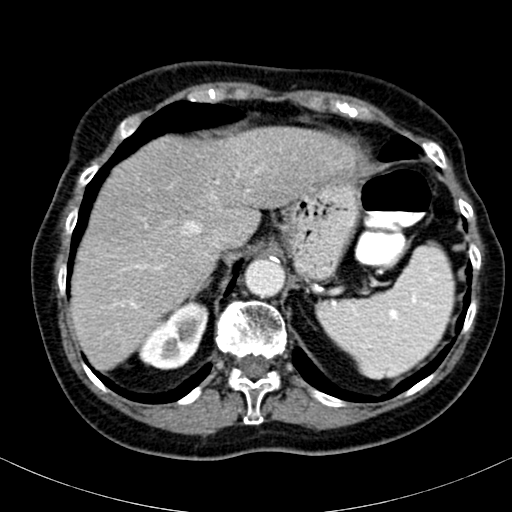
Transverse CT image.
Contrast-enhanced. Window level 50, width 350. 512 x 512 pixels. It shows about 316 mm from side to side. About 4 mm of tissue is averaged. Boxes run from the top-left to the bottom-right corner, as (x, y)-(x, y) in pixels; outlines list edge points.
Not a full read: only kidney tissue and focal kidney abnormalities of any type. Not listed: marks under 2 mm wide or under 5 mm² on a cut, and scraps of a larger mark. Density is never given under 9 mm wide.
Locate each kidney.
Right kidney (139, 303)-(210, 371); the slice crosses its upper third. The left kidney is not seen on this cut.
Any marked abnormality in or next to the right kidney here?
No. The right kidney shows no marked focal abnormality here.
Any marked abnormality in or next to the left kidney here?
No.